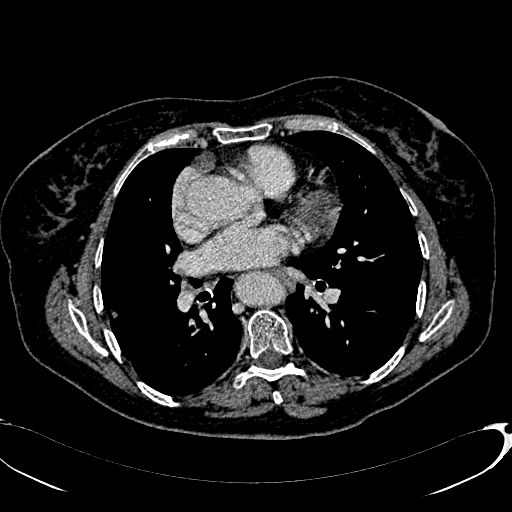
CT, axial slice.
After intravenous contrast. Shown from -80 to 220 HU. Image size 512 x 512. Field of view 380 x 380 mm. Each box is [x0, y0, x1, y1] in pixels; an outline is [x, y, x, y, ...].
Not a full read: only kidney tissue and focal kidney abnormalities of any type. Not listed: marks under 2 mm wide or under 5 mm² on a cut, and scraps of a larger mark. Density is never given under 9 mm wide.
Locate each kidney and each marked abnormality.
No kidney is on this slice, which lies roughly 12 cm above the level of the kidneys.